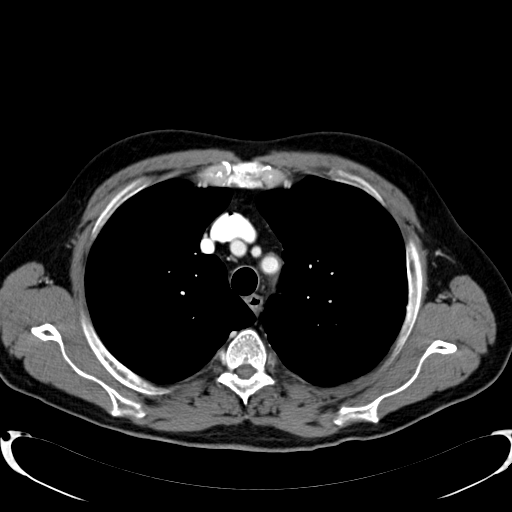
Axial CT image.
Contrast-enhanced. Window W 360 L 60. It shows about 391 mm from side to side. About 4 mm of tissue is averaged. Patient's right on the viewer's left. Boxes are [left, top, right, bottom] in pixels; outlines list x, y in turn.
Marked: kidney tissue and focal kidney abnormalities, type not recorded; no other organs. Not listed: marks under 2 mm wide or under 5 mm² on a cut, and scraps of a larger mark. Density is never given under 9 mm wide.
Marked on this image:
No kidney is on this slice, which lies about 24 cm above the level of the kidney.